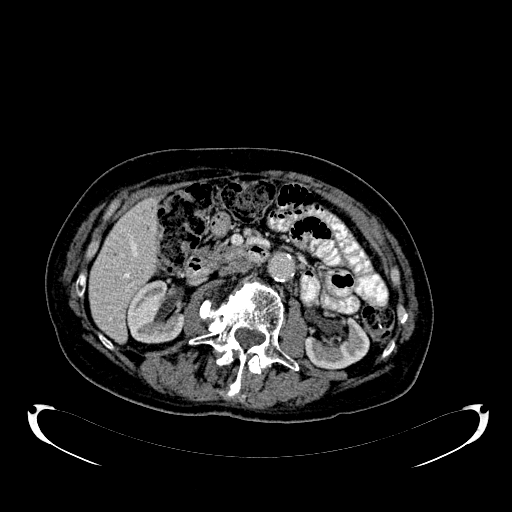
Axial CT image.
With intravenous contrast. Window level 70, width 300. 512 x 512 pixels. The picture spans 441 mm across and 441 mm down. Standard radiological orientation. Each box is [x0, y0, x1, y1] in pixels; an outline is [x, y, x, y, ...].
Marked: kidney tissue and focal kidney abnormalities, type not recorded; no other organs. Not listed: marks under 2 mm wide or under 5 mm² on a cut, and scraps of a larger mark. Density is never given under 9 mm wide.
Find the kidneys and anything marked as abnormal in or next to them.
Right kidney [126, 279, 185, 346], cut through its interpolar region. Left kidney [303, 316, 371, 371], cut through its interpolar region.
No focal abnormality is marked in either kidney on this image.